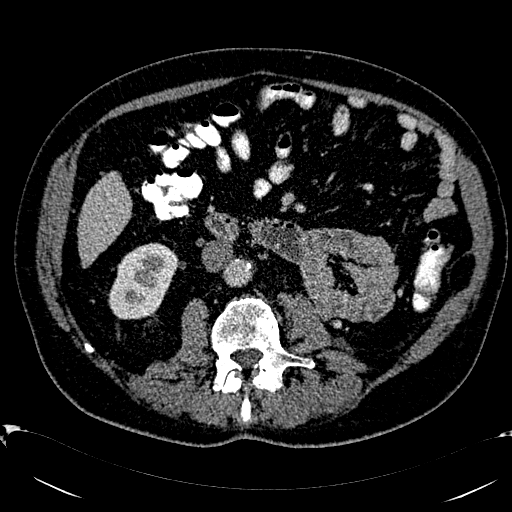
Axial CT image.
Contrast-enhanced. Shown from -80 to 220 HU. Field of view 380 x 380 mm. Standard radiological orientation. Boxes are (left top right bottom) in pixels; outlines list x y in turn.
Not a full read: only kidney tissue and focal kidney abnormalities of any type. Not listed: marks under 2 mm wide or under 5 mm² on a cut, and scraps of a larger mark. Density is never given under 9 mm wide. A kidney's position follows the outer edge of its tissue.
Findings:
Right kidney tissue: (107 241 180 321); the slice crosses its lower third. No left kidney on this image.
The right kidney shows no marked abnormality here.